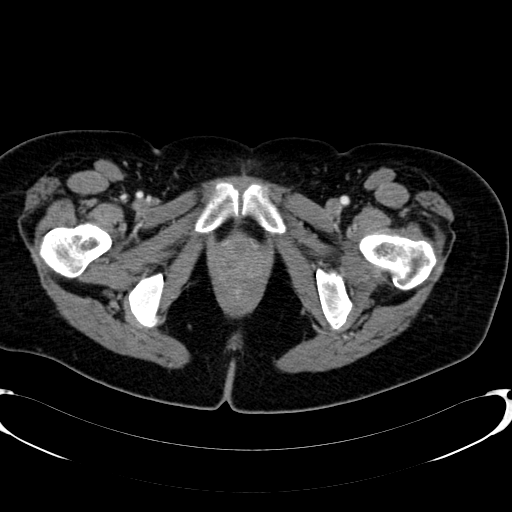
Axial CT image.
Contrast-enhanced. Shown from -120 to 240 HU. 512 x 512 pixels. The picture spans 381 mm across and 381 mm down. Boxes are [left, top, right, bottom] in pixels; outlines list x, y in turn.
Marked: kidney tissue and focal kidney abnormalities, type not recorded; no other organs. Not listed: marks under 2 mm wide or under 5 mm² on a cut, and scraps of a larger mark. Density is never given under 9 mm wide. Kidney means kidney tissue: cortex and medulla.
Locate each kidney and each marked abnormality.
No kidney is on this slice, which lies roughly 19 cm below the level of the kidneys.